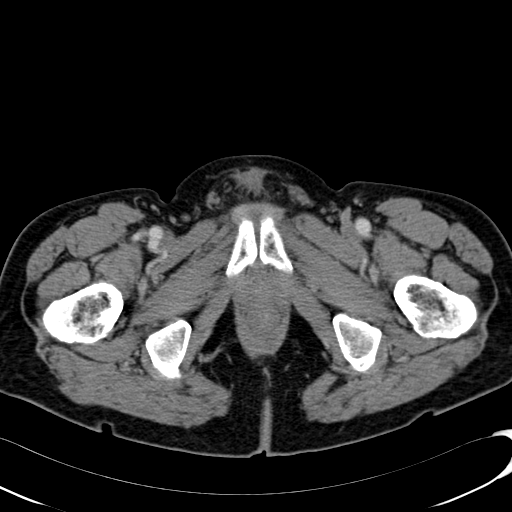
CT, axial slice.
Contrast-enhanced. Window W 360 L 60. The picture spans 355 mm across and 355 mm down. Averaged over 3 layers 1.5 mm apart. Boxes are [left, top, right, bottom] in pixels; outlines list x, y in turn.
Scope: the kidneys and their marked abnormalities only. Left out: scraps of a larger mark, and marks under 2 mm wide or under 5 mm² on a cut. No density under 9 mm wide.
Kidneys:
This slice is about 20 cm below the level of the kidneys and shows no kidney.